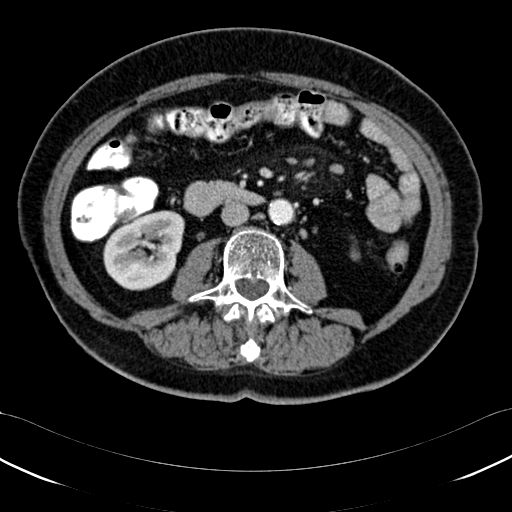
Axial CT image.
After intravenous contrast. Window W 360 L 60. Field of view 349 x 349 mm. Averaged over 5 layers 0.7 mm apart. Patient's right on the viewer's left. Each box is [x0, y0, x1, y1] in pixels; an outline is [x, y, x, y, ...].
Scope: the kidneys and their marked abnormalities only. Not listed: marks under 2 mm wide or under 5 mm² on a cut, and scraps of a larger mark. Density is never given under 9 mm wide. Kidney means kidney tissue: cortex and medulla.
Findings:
Right kidney tissue: outline [158, 211, 173, 211, 174, 213, 178, 213, 185, 222, 182, 245, 180, 246, 179, 252, 176, 255, 175, 268, 173, 269, 172, 274, 164, 282, 158, 283, 153, 288, 138, 290, 125, 289, 121, 285, 119, 285, 107, 271, 103, 258, 104, 248, 106, 247, 107, 241, 109, 240, 110, 236, 120, 227, 134, 222, 139, 217, 143, 217], at the level of its lower pole. Left kidney [349, 234, 361, 262].
No focal abnormality is marked in either kidney on this image.